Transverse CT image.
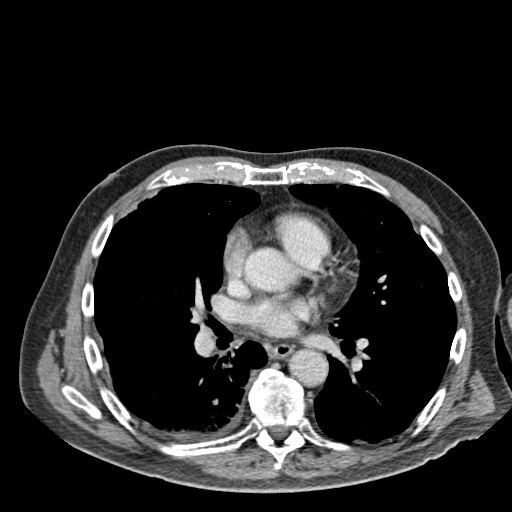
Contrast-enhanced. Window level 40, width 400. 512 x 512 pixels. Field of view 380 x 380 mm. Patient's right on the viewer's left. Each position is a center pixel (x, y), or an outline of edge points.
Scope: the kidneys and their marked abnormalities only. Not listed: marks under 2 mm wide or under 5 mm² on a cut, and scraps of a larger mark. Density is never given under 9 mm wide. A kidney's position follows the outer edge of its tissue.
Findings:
The slice lies above the level of the kidney, by about 13 cm; no kidney tissue is cut.